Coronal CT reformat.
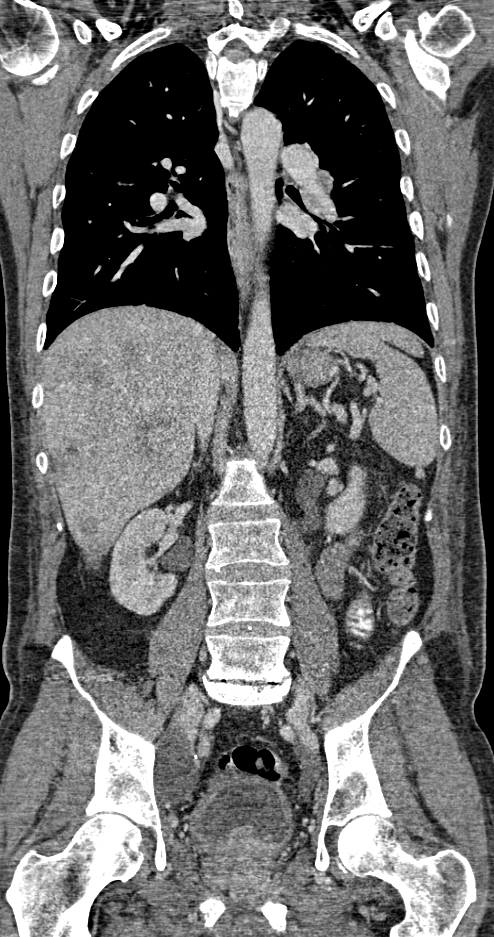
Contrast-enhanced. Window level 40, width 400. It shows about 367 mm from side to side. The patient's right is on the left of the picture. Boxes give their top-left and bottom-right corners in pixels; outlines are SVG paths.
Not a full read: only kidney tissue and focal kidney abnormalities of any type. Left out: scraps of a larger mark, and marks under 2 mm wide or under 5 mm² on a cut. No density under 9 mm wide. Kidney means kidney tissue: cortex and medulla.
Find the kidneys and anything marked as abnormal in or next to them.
Right kidney tissue: outline M155 507L160 509L164 513L165 520L158 539L146 551V562L148 567L155 571L160 577H161L165 573H171L176 576L177 582L173 591L156 613L140 615L124 606L119 600L114 597L111 582L109 579V571L112 568L115 547L118 540L124 532V529L137 515L145 510Z. Left kidney tissue: outline M356 463L360 464V467L363 471L364 480L365 505L363 508L362 519L357 525L345 531H331L326 526V515L336 497L339 496L345 489L350 479V473L354 467V464Z.
No focal abnormality is marked in either kidney on this image.